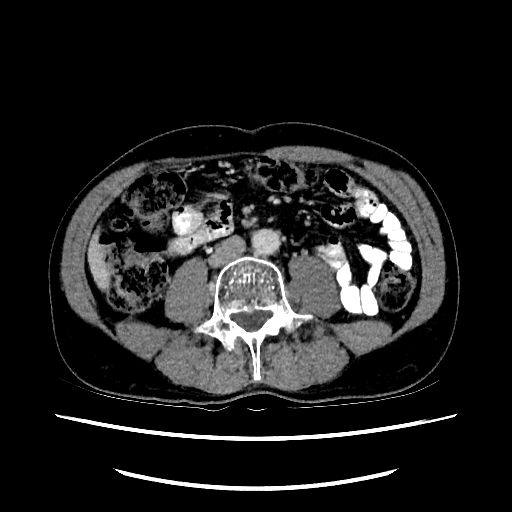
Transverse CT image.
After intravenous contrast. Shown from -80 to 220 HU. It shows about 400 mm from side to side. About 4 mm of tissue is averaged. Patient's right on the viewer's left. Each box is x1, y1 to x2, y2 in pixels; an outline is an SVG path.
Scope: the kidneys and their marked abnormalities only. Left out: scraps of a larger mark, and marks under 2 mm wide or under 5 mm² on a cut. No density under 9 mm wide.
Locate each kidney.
No kidney is on this slice, which lies less than 3 cm below the level of the kidneys.
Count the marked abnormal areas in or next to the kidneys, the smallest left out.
None.